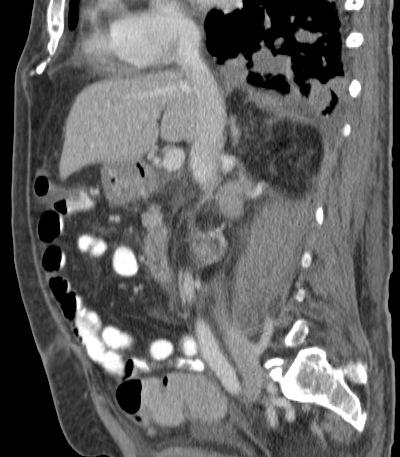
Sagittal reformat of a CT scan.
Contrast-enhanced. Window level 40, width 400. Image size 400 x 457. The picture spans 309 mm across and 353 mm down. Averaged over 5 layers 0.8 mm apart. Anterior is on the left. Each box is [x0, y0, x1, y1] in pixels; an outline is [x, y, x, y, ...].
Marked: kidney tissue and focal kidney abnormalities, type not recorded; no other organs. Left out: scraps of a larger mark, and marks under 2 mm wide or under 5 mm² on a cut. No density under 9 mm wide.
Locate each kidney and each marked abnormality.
Right kidney tissue: in two parts, [191, 239, 217, 252] and [192, 251, 219, 267].
Right renal focal abnormality, at [192, 246, 221, 259]; only its edge is cut here.